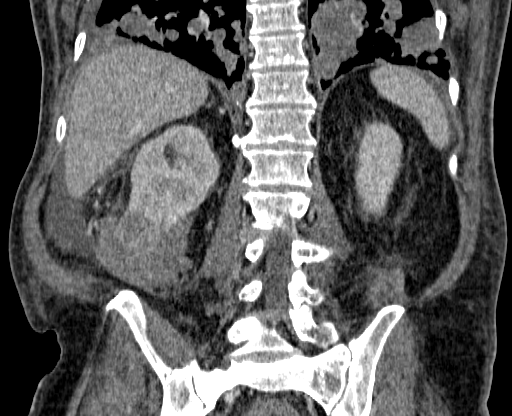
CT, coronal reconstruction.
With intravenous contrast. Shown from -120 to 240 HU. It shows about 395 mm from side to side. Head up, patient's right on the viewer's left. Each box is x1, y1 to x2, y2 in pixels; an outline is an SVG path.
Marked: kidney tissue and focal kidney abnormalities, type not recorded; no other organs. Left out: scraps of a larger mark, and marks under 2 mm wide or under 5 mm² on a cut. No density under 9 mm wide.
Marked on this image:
Right kidney tissue: outline M177 124H192L199 128L205 134L209 142V145L218 160L219 165V173L212 189L206 195L199 208L194 212L193 218H183L181 220L161 222L154 218H143L140 214H127L125 216H119L126 209L130 203L132 193V170L134 168V161L137 152L145 142H147L151 138H155L171 126Z. The left renal parenchyma is at x1=353 y1=120 x2=405 y2=218.
| Finding | Site and notes | Size | Density | Location |
|---|---|---|---|---|
| abnormality, right kidney | lateral part | 83 mm | mean about 50 HU, darker than the nearby kidney tissue (about 100 HU) | outline M125 214H142L145 218H156L163 222H168L170 220H179L181 218H195L187 235V251L184 254L187 258L191 259L189 264V270L188 272H183L172 281L173 282H179V286L177 288L163 291L165 292H170L150 294L144 288L132 284L126 280H117L114 278V274H111L106 270H103L98 260L94 258L97 254L96 251L99 249L97 247H95L97 243L95 235L98 229L94 225L97 218H105L107 216H123Z |
The left kidney shows no marked abnormality here.